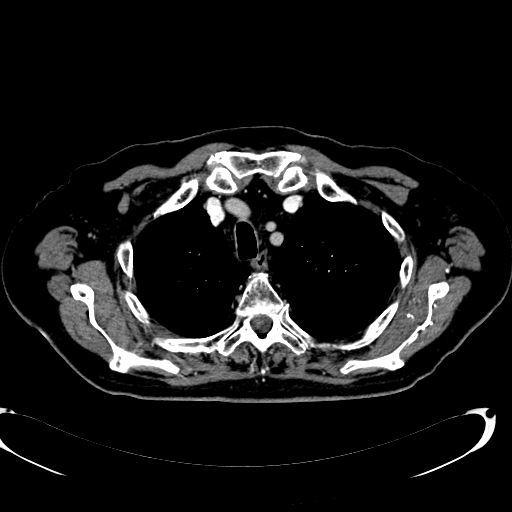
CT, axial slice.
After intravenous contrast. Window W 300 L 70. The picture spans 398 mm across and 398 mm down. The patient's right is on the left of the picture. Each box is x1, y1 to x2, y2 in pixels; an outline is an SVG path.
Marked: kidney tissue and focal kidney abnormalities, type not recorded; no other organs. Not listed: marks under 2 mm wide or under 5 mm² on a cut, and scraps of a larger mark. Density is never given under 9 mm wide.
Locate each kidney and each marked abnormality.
The slice lies above the level of the kidneys, by roughly 21 cm; no kidney tissue is cut.